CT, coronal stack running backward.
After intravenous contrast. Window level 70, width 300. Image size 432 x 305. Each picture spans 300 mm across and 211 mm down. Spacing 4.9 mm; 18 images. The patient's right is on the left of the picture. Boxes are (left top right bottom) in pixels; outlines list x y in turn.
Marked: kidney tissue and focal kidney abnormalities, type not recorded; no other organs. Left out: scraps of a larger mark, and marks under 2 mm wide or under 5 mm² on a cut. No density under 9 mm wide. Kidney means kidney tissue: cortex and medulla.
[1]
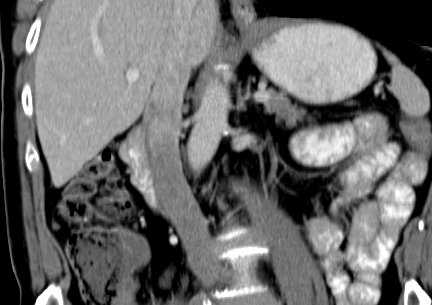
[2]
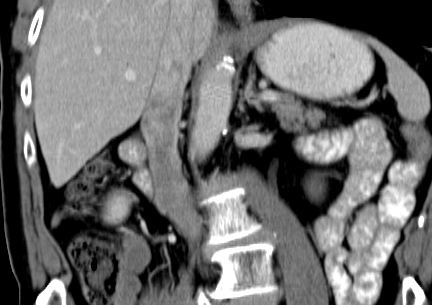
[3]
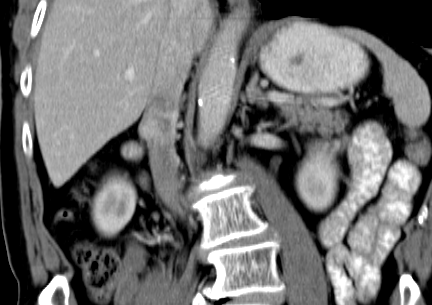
Right kidney: first seen on image 2. The left kidney comes into view on image 3. Image 3: right kidney (90 177 137 234) and left kidney (293 156 340 212). Images 1 to 3: no focal abnormality recorded.
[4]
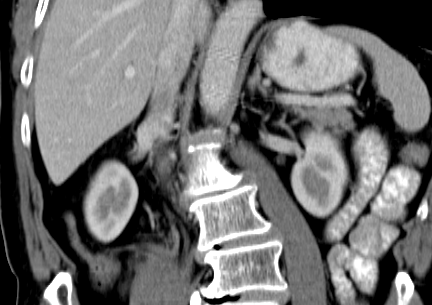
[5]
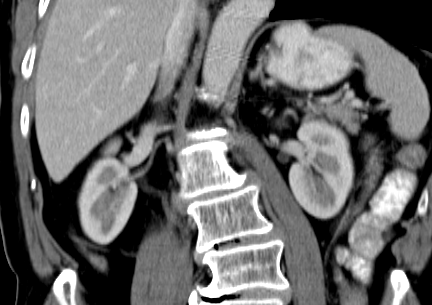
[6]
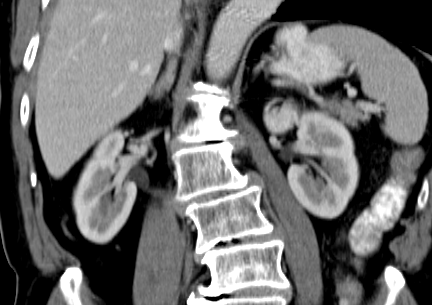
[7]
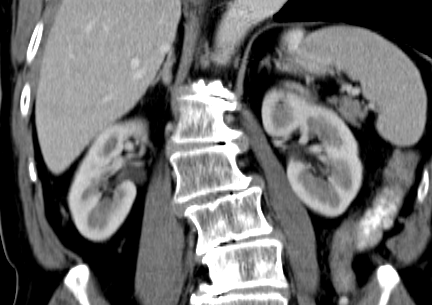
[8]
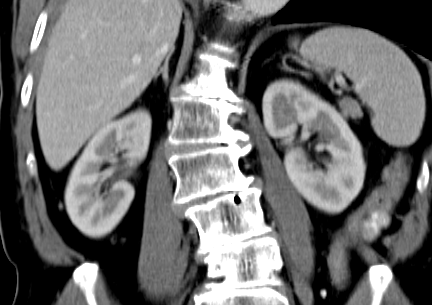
Image 8: right kidney (62 110 152 240) and left kidney (260 79 366 215). Images 4 to 8: no focal abnormality recorded.
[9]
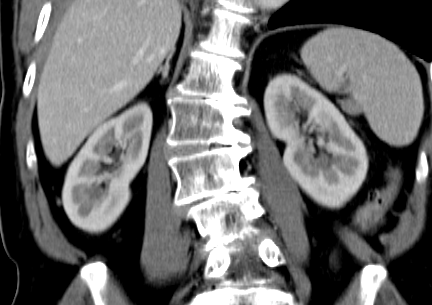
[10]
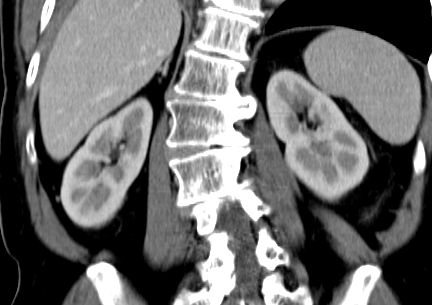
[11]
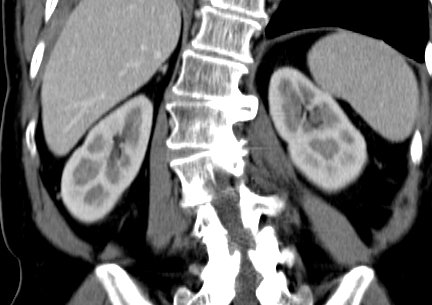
Image 9: right kidney (59 101 155 234) and left kidney (262 72 370 208). Images 9 to 11: no focal abnormality recorded.
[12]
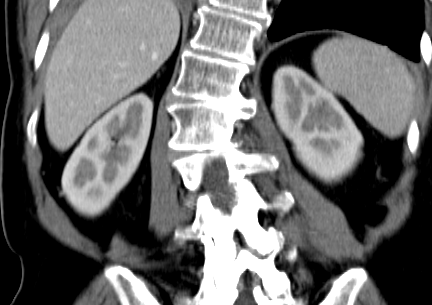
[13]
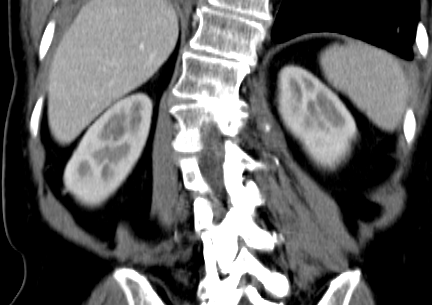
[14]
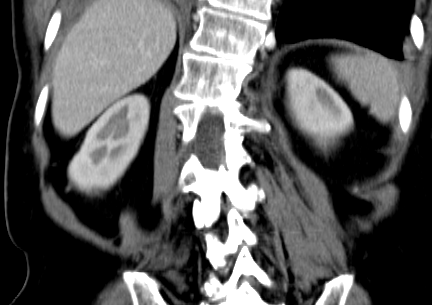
On image 14, right kidney (69 91 151 192) and left kidney (285 66 354 145). No focal abnormality is marked on images 12 to 14.
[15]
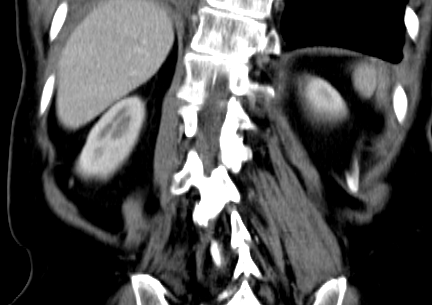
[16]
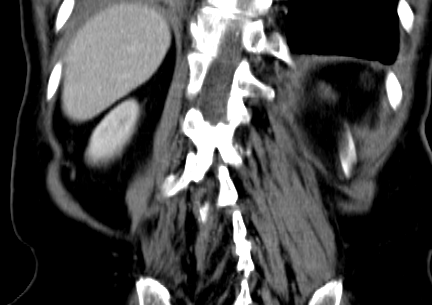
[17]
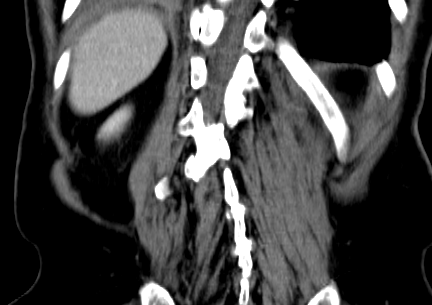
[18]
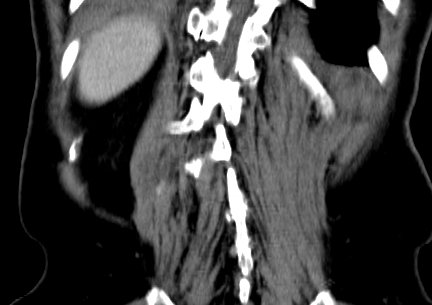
On image 17, right kidney (98 105 131 139). Images 15 to 18: no focal abnormality recorded. Left kidney: last seen on image 15. The right kidney ends on image 17.
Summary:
The right kidney measures about 11.5 cm from pole to pole (tissue volume about 150 mL), with no marked focal abnormalities.
The left kidney measures about 11.5 cm from pole to pole (tissue volume about 160 mL), with no marked focal abnormalities.